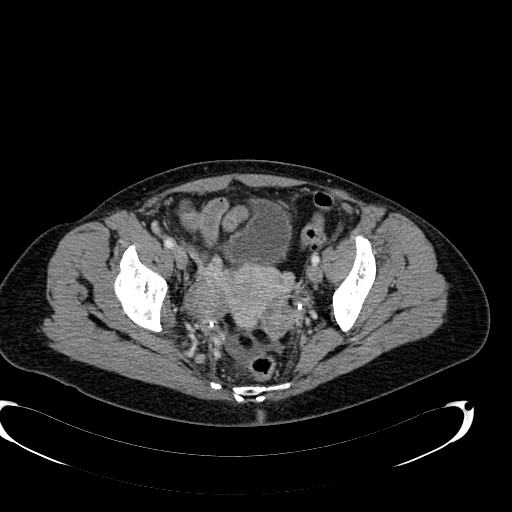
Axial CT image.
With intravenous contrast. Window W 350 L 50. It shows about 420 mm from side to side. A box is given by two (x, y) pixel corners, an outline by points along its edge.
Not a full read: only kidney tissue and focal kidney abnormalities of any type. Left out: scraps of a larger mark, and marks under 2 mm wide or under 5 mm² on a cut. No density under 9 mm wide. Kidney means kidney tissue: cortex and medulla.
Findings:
This slice is about 14 cm below the level of the kidneys and shows no kidney.